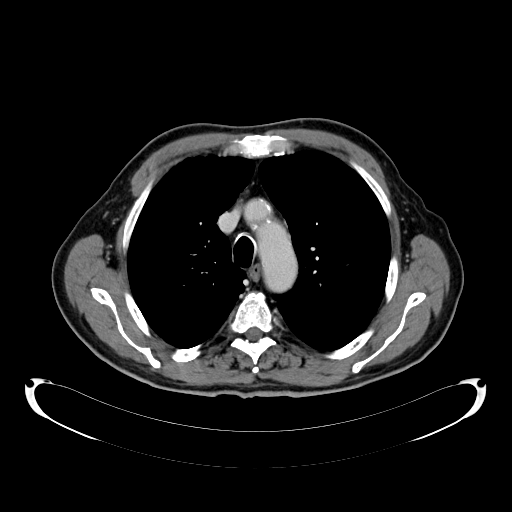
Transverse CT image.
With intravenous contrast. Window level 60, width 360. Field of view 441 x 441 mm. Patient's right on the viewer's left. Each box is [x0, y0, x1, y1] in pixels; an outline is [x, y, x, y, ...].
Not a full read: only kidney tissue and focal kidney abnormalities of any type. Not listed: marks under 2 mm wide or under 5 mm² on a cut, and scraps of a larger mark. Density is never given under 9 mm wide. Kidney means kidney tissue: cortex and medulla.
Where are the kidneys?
The slice lies above the level of the kidneys, by about 20 cm; no kidney tissue is cut.
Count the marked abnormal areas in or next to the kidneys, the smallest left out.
None.